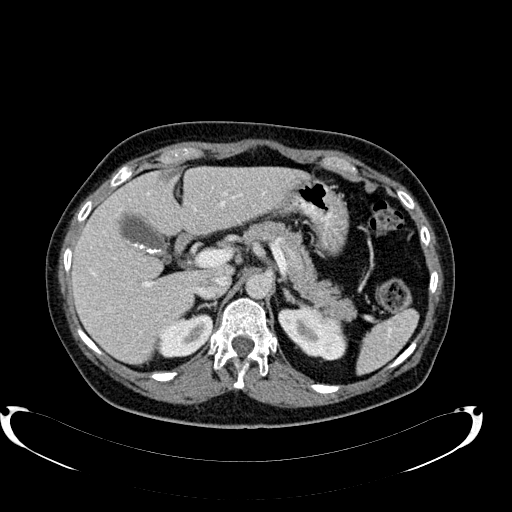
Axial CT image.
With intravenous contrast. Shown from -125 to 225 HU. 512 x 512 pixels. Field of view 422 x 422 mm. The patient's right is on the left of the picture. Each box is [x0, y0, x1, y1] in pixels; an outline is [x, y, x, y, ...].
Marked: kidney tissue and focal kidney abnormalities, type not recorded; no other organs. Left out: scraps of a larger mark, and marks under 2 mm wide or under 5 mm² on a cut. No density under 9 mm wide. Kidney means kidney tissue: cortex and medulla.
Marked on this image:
Right kidney [157, 313, 214, 357], cut through its upper third. Left kidney tissue: [277, 304, 349, 362]; the slice crosses its upper third.
No focal abnormality is recorded in either kidney on this cut.